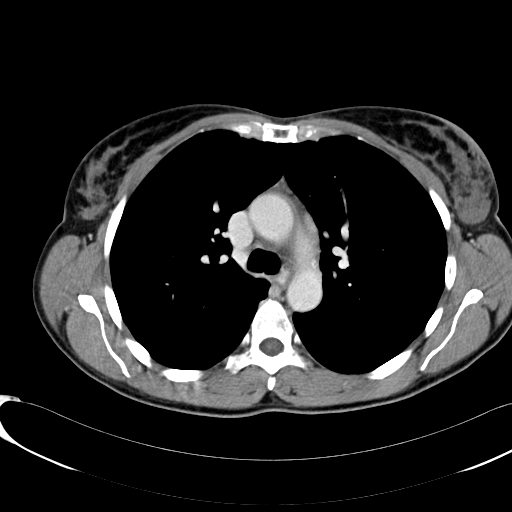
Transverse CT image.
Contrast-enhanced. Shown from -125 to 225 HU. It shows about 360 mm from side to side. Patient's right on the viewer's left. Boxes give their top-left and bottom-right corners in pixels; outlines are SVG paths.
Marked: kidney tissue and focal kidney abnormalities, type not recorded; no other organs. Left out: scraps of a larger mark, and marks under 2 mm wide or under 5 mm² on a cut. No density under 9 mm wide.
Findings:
This slice is about 15 cm above the level of the kidneys and shows no kidney.